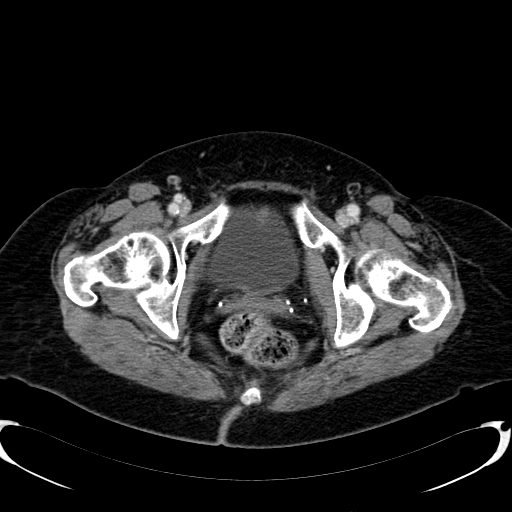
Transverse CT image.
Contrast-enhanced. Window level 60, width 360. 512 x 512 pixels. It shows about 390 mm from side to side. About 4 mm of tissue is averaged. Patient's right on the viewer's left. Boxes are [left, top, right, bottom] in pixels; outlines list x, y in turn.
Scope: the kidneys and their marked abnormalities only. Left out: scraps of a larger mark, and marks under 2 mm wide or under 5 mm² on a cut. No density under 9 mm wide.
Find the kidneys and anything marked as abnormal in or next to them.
This slice is about 18 cm below the level of the kidney and shows no kidney.